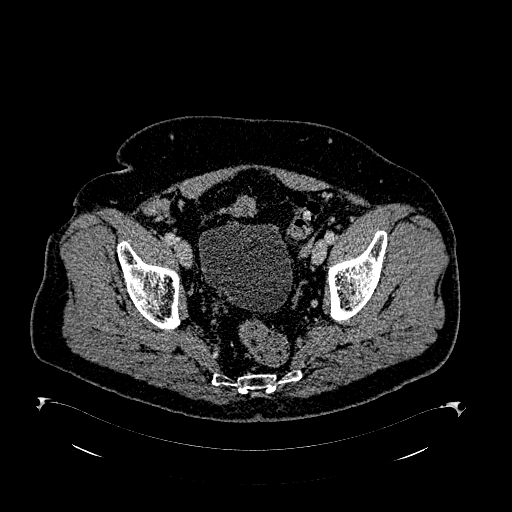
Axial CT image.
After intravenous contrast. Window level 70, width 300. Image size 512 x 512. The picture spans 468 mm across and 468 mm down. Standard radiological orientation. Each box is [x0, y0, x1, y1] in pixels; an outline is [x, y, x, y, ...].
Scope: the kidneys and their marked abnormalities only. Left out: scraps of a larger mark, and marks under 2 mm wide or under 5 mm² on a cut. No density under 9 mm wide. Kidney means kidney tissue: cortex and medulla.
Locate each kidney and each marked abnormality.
No kidney is on this slice, which lies roughly 18 cm below the level of the kidneys.